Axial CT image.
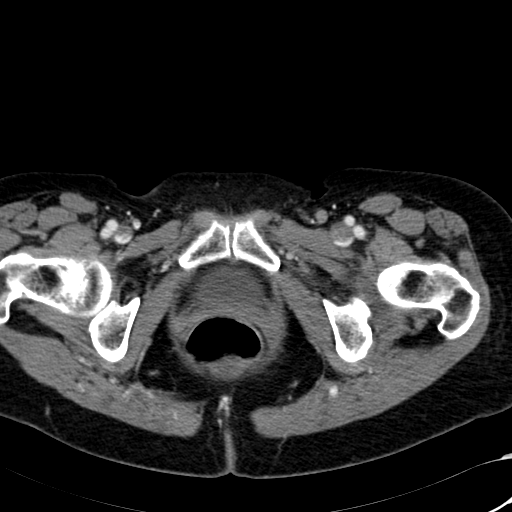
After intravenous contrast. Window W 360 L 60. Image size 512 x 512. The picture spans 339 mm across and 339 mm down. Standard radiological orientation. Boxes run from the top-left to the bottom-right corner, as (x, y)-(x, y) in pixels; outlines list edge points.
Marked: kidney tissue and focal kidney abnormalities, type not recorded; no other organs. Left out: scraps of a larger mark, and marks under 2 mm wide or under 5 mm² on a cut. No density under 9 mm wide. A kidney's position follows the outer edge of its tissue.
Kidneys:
This slice is about 19 cm below the level of the kidney and shows no kidney.